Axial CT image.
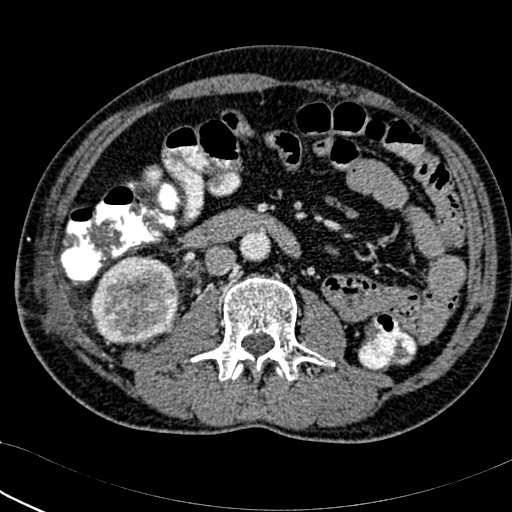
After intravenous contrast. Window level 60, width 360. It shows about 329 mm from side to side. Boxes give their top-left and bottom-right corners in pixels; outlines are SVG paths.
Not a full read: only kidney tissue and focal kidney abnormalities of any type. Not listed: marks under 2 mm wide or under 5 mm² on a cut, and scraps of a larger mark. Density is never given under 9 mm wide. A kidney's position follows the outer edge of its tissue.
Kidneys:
Right kidney tissue: outline M131 258H144L163 262L165 266L173 272L176 291L170 289L168 285H169L165 284V281L149 277L142 278L139 276L136 277L131 284H113L109 286L107 288V293L109 296H108L111 297V301H108L106 303L108 308L104 311L105 313L108 315L114 307H118L119 311L116 313L115 319L108 322V327L111 330H120L127 336H135L140 334L148 327L160 323L165 318L168 308L164 301L166 299H172V294L176 292L178 296V313L176 318L170 325L169 329L167 327L163 332L165 334H160H159L161 336L152 337L150 340L120 342L116 339L107 337L99 328L98 320L96 318L94 309V299L95 294L105 275L118 264Z; the slice crosses its lower pole. The left kidney is not seen on this cut.
The right kidney has a focal lesion of 49 x 37 mm, outline M137 276L143 278L150 277L166 281L165 283L169 284V287L173 289L175 293L171 295L173 296L170 297L173 299H167L164 302L168 308L167 315L161 323L149 327L139 335L126 336L119 330H110L108 328V321H111L115 318V314L119 310V309L117 307H115L109 315L105 314L104 310L106 308L109 309L112 308L106 305L107 301L111 300V298L108 297L110 295L107 294V287L112 284H130Z; average density 70 HU, hypodense to the adjacent parenchyma (150 HU).